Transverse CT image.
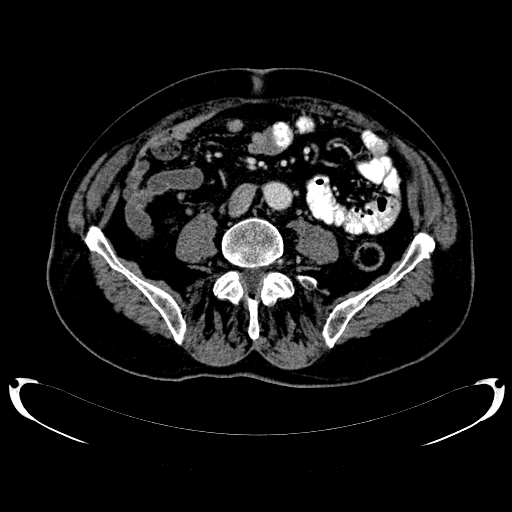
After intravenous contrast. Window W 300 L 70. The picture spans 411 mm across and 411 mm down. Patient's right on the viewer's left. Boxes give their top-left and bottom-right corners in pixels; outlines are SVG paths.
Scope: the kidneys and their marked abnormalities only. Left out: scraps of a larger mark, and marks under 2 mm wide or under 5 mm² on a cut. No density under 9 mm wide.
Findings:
The slice lies below the level of the kidneys, by less than 3 cm; no kidney tissue is cut.